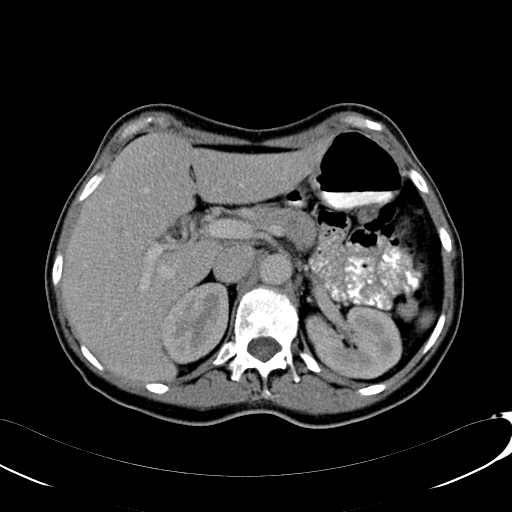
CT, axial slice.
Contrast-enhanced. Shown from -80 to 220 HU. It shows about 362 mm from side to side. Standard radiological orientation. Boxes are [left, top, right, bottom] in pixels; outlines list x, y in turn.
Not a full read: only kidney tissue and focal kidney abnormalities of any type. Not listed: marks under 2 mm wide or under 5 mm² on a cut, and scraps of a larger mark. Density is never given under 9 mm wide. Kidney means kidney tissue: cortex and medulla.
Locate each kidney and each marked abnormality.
Right kidney tissue: outline [209, 283, 221, 284, 221, 286, 225, 289, 227, 288, 229, 297, 229, 319, 226, 331, 213, 348, 209, 352, 201, 356, 199, 360, 189, 362, 187, 364, 176, 363, 179, 361, 169, 355, 163, 345, 160, 336, 161, 325, 174, 304, 181, 297, 190, 290]; the slice crosses its upper pole. Left kidney tissue: outline [356, 307, 371, 308, 388, 316, 396, 325, 402, 342, 401, 356, 393, 367, 382, 375, 370, 379, 350, 377, 340, 374, 327, 367, 317, 356, 316, 348, 308, 336, 306, 330, 307, 319, 311, 316, 320, 316, 325, 320, 333, 334, 343, 343, 344, 346, 349, 350, 353, 350, 358, 345, 360, 338, 350, 330, 348, 312, 352, 308]; the slice crosses its mid portion.
No lesion is recorded in either kidney on this cut.